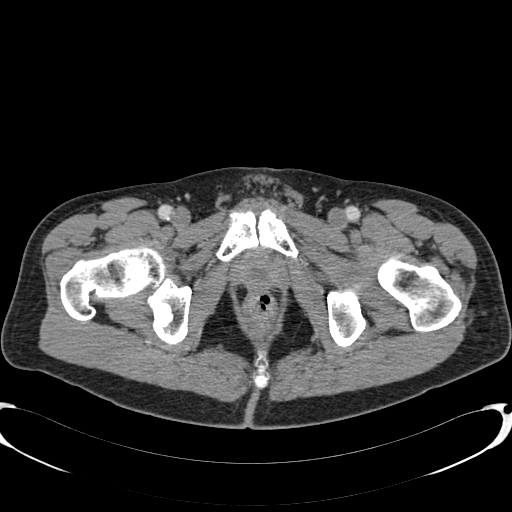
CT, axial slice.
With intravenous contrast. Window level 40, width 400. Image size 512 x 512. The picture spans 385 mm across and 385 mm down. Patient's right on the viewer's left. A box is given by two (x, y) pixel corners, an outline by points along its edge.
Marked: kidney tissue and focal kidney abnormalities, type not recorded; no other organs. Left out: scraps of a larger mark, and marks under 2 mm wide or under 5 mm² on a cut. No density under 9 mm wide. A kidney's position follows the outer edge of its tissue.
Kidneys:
This slice is about 18 cm below the level of the kidneys and shows no kidney.